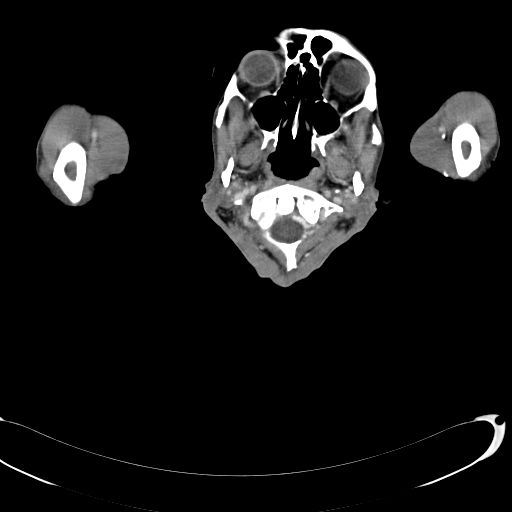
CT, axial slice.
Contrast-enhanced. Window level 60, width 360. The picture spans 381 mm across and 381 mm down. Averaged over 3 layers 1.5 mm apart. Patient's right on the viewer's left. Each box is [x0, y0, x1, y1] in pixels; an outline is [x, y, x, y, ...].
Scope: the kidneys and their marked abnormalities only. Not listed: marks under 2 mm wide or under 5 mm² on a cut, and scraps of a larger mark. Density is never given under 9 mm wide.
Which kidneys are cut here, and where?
This slice is about 43 cm above the level of the kidney and shows no kidney.
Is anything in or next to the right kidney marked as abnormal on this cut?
No.
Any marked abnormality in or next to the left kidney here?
No.